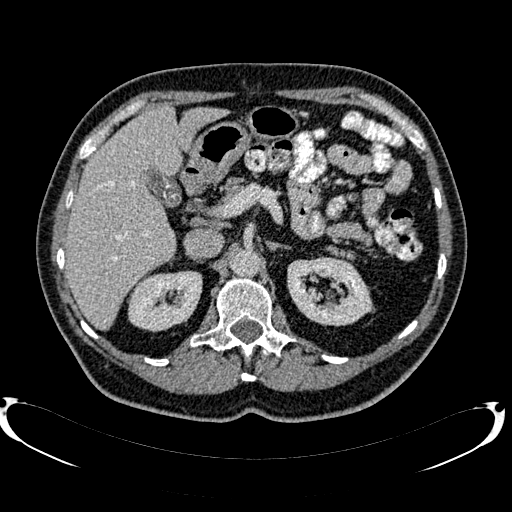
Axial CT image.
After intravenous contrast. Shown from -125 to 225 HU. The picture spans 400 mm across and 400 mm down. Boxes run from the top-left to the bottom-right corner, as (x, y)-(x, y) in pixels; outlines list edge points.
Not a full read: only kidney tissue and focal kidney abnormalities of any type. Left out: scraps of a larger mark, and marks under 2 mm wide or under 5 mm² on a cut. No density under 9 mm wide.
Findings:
The right renal parenchyma is at (127, 270)-(205, 334), cut through its upper pole. Left kidney (286, 256)-(373, 327).
No focal abnormality is marked in either kidney on this image.